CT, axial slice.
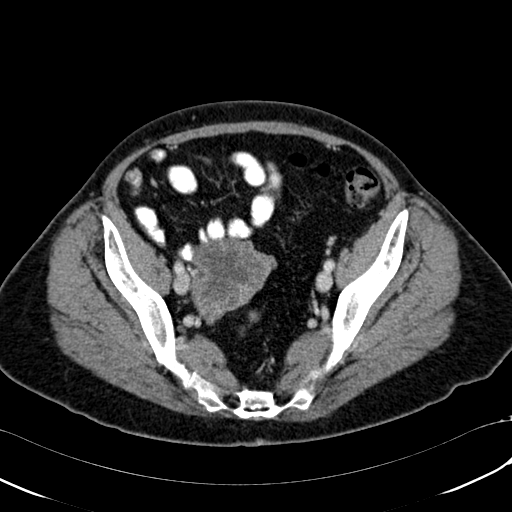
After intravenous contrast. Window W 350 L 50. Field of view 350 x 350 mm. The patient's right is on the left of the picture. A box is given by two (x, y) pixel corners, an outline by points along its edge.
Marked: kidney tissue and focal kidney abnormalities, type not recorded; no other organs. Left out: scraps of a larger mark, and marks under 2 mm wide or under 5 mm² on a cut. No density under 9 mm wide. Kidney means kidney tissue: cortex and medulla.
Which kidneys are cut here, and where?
The slice lies below the level of the kidneys, by roughly 10 cm; no kidney tissue is cut.
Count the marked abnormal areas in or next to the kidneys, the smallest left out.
None.